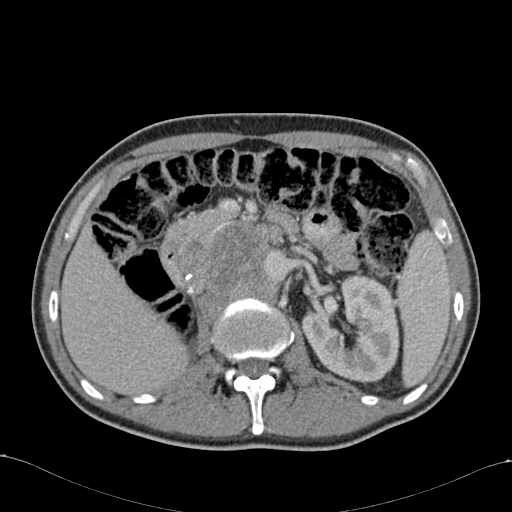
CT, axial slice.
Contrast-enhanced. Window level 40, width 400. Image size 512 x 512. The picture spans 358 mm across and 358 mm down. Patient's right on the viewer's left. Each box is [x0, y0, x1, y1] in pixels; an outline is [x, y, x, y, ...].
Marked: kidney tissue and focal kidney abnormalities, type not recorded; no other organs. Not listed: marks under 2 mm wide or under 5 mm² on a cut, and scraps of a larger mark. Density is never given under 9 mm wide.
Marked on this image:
There is no right kidney. Left kidney [300, 274, 401, 384].
No lesion is recorded in the left kidney on this cut.